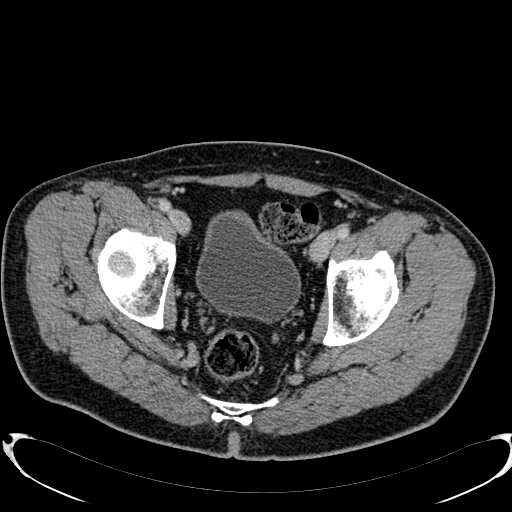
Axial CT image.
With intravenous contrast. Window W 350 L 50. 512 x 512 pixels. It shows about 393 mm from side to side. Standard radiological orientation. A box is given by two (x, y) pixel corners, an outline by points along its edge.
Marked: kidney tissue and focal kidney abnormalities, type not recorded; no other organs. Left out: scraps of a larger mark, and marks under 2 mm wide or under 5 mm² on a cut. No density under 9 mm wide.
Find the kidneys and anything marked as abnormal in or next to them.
The slice lies below the level of the kidneys, by roughly 14 cm; no kidney tissue is cut.